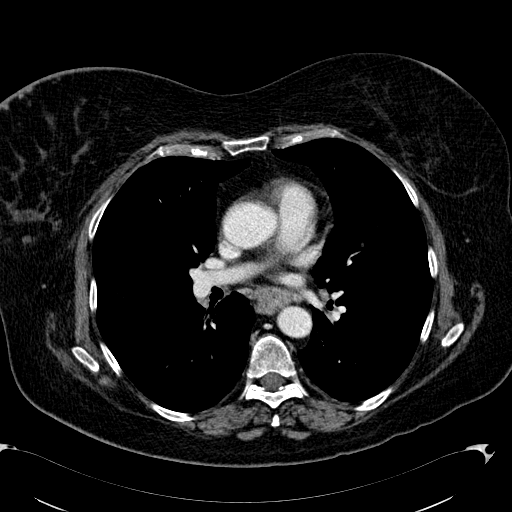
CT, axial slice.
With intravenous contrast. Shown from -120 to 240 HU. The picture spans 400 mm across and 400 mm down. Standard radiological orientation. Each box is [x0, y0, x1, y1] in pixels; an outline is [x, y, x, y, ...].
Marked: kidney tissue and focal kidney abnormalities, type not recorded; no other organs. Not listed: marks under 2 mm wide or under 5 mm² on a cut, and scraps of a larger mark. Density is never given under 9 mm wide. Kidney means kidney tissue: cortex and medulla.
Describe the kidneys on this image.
This slice is roughly 11 cm above the level of the kidneys and shows no kidney.